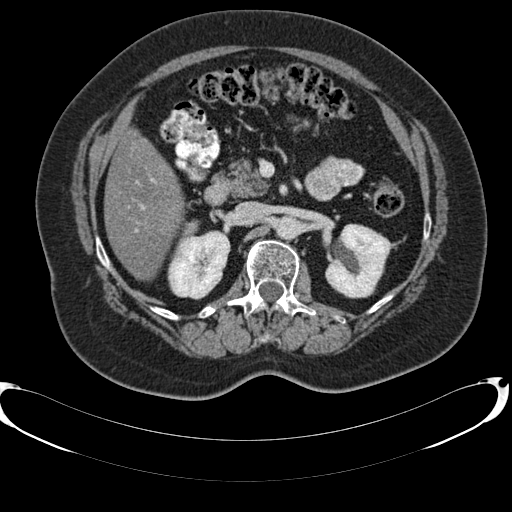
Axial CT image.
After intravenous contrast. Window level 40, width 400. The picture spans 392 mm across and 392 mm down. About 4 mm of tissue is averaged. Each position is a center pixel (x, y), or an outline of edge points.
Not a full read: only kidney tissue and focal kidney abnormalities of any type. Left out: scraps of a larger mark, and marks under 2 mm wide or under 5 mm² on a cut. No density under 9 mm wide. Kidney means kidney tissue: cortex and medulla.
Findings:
Right kidney tissue: outline (191, 223) (196, 224) (196, 229) (192, 234) (193, 237) (201, 238) (208, 235) (210, 232) (218, 232) (223, 233) (230, 243) (230, 253) (227, 258) (225, 268) (222, 271) (220, 283) (218, 281) (204, 297) (200, 299) (177, 296) (174, 293) (170, 283) (170, 266) (172, 259) (180, 242) (185, 238) (186, 229). Left kidney tissue: outline (350, 224) (366, 226) (365, 227) (367, 229) (384, 237) (390, 243) (389, 255) (379, 283) (371, 295) (363, 298) (347, 296) (337, 291) (330, 286) (326, 278) (326, 270) (328, 266) (334, 261) (340, 262) (351, 273) (357, 273) (363, 268) (356, 256) (356, 251) (350, 246) (344, 245) (342, 239) (342, 231) (344, 230) (345, 226); the slice crosses its interpolar region.
No focal abnormality is marked in either kidney on this image.